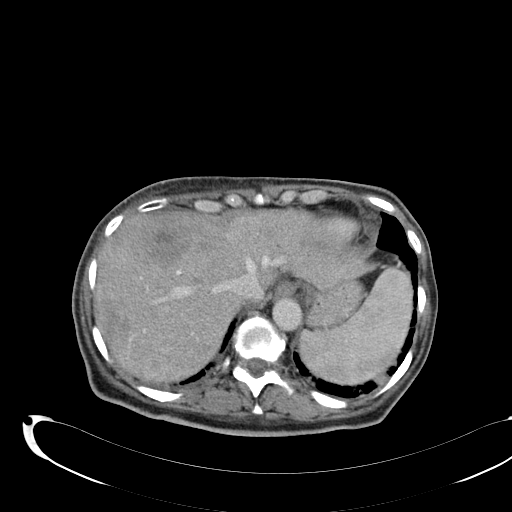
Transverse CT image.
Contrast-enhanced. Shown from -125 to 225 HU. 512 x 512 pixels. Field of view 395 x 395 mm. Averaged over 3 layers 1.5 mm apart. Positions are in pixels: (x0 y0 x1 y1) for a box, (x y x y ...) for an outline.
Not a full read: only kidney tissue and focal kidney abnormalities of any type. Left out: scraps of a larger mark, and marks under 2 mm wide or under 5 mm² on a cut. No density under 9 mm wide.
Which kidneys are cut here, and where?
The slice lies above the level of the kidneys, by less than 3 cm; no kidney tissue is cut.
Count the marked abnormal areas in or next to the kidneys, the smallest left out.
None.